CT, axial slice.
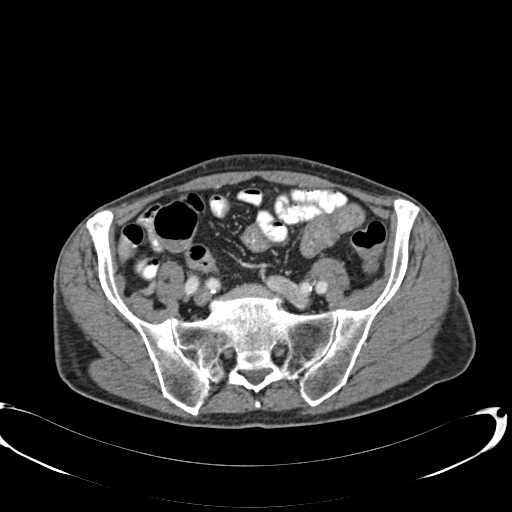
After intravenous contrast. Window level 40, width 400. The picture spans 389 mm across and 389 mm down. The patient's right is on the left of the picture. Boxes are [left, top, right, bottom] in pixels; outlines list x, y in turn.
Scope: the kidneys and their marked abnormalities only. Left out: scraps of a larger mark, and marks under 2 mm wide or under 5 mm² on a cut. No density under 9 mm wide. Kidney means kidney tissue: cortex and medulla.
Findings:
The slice lies below the level of the kidney, by roughly 8 cm; no kidney tissue is cut.